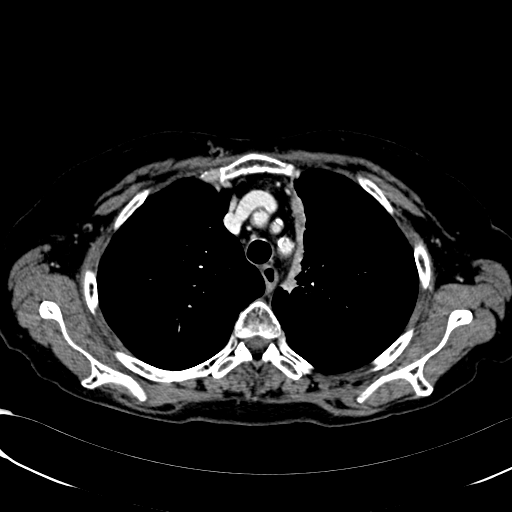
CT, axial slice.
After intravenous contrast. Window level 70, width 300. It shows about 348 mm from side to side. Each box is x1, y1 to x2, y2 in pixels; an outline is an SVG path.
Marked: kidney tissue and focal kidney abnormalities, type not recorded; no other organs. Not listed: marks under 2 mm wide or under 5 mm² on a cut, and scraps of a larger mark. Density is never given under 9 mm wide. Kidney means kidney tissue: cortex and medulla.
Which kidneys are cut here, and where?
This slice is roughly 21 cm above the level of the kidneys and shows no kidney.
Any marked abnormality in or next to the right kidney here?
No.
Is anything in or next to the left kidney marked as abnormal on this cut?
No.